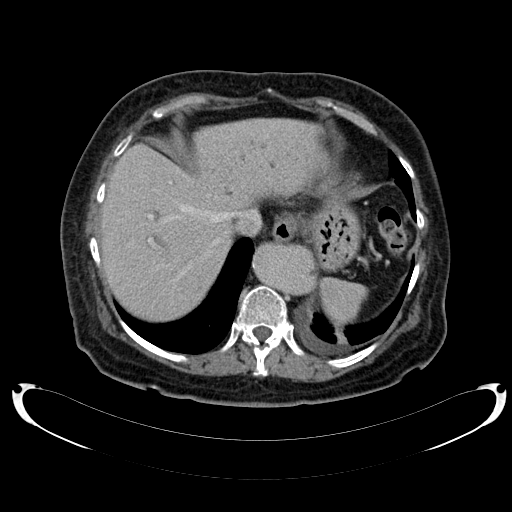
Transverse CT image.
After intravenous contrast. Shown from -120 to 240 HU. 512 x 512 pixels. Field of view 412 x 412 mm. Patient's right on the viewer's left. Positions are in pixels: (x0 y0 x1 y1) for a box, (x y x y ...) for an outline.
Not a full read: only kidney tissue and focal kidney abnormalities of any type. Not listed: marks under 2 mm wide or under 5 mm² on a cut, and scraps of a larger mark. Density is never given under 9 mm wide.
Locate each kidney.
This slice is about 4 cm above the level of the kidneys and shows no kidney.
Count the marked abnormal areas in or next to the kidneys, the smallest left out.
None.